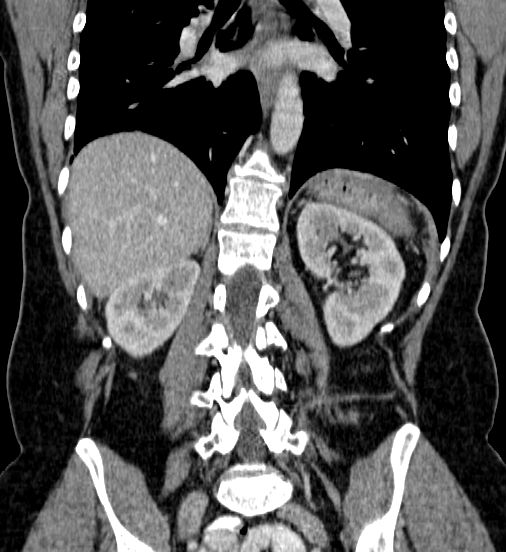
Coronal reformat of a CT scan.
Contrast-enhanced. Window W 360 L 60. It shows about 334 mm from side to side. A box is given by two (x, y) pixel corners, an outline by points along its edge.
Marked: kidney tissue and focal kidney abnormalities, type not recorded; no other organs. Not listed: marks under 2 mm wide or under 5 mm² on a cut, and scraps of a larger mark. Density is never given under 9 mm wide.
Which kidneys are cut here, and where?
The right renal parenchyma is at (103, 258)-(202, 361). The left renal parenchyma is at (295, 200)-(407, 348).
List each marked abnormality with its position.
No focal abnormality is marked in either kidney on this image.